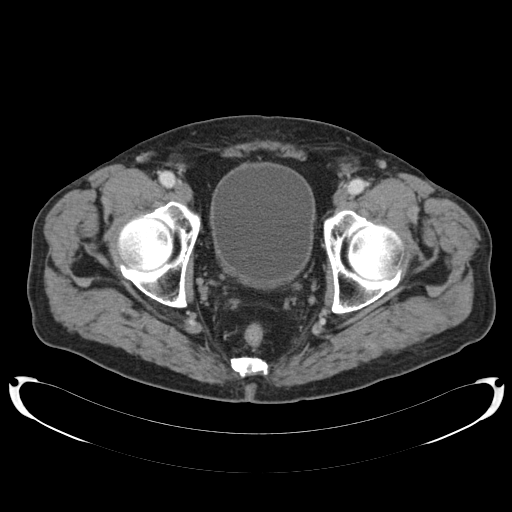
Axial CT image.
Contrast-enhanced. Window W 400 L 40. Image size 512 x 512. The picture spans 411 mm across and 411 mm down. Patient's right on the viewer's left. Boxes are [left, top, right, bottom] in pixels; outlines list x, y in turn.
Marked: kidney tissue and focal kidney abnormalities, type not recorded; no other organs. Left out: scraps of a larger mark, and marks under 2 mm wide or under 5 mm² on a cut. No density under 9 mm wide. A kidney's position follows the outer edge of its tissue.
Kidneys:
The slice lies below the level of the kidneys, by about 14 cm; no kidney tissue is cut.